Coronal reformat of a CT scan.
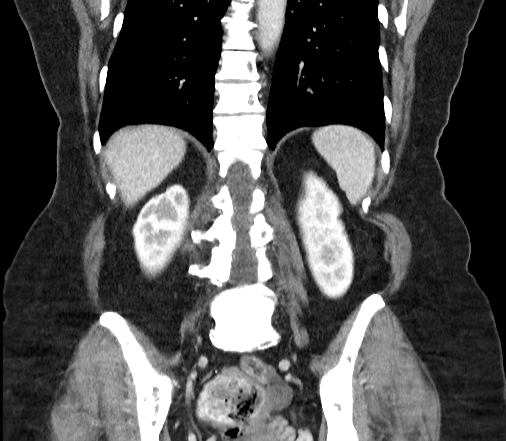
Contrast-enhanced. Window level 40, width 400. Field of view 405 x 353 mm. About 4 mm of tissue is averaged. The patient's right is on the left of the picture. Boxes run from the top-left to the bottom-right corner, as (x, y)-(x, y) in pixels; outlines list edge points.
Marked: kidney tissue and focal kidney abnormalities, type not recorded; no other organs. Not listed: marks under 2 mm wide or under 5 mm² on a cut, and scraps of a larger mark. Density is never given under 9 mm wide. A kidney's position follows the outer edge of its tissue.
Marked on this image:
Right kidney tissue: outline (175, 184) (181, 185) (187, 192) (189, 201) (187, 226) (178, 245) (167, 262) (162, 268) (160, 268) (156, 273) (152, 274) (146, 271) (146, 269) (139, 260) (135, 249) (135, 238) (132, 230) (145, 204) (150, 199) (158, 196) (161, 193) (165, 193) (170, 187). Left kidney tissue: outline (309, 175) (314, 175) (321, 179) (336, 196) (341, 209) (338, 218) (344, 226) (344, 232) (347, 236) (354, 257) (352, 264) (352, 281) (344, 294) (341, 297) (337, 298) (328, 297) (314, 279) (314, 274) (310, 266) (309, 257) (305, 247) (305, 241) (303, 239) (303, 232) (299, 222) (300, 200) (303, 196) (304, 183).
Right renal focal abnormality, at (154, 193)-(160, 198); only its edge is cut here.
No focal abnormality is recorded in the left kidney on this cut.